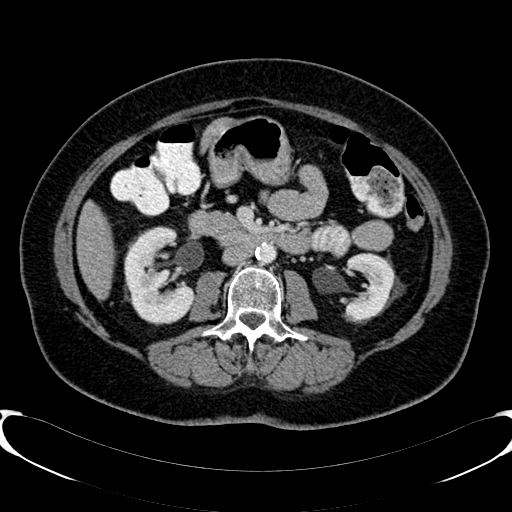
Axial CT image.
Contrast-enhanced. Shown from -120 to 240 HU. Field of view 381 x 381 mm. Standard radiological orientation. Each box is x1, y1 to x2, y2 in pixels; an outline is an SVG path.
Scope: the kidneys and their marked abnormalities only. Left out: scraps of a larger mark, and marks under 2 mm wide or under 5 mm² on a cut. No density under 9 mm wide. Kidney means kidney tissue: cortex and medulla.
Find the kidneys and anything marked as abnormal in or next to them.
Right kidney x1=122 y1=225 x2=196 y2=326. Left kidney x1=343 y1=251 x2=396 y2=326.
Left renal focal lesion, at x1=347 y1=315 x2=354 y2=321; under 5 mm on this cut.
The right kidney shows no marked focal lesion here.